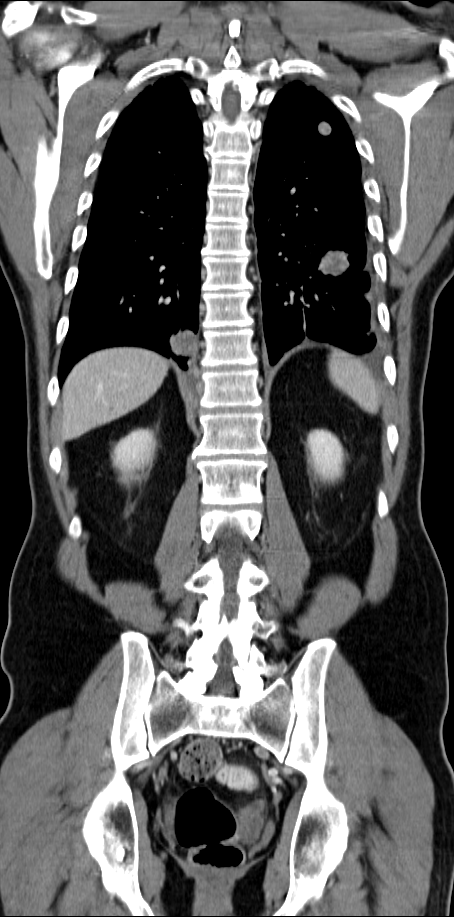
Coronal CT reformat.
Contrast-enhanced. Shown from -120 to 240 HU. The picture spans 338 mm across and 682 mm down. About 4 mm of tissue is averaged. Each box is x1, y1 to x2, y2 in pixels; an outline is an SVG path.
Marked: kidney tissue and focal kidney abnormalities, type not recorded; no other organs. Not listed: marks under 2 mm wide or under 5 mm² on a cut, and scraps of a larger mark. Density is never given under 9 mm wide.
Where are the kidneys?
Right kidney tissue: outline M139 432L149 433L152 436V460L144 467L139 474H121L119 467L114 463V450L116 446L125 438L132 433Z. Left kidney tissue: outline M316 430H324L329 432L335 436L342 446V477L337 478L335 480H324L317 474L312 463L308 447L309 437Z.
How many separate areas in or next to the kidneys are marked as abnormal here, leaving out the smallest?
None.
No focal abnormality is marked in either kidney on this image.